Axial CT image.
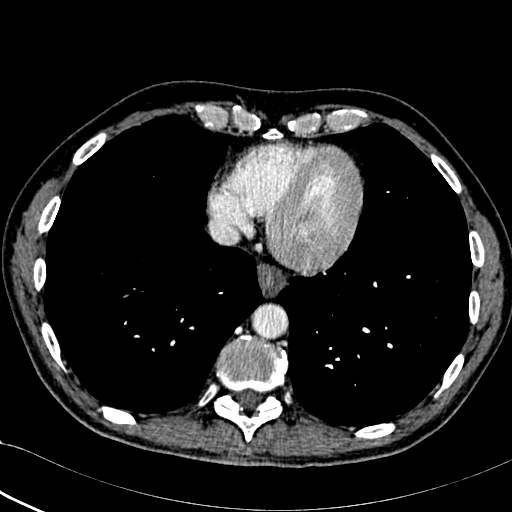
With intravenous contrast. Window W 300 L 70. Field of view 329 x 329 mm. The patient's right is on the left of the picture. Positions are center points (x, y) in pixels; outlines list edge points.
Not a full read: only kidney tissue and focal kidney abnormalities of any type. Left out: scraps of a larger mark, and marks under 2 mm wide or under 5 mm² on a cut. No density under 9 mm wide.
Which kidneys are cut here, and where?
No kidney is on this slice, which lies about 6 cm above the level of the kidney.
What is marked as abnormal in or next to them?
None.